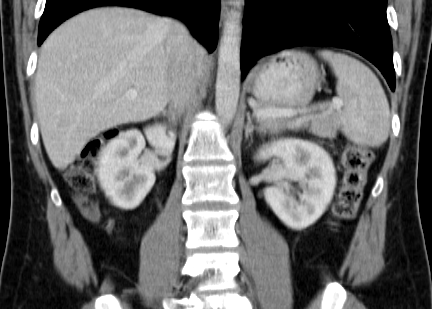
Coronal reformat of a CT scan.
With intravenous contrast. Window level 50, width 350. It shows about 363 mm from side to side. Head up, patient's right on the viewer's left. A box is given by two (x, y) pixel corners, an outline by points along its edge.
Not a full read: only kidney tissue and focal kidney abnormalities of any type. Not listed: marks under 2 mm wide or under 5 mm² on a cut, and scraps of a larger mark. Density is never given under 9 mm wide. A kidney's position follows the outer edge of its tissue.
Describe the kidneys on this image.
The right renal parenchyma is at (94, 123)-(176, 212). The left renal parenchyma is at (256, 137)-(339, 233).
No focal abnormality is marked in either kidney on this image.